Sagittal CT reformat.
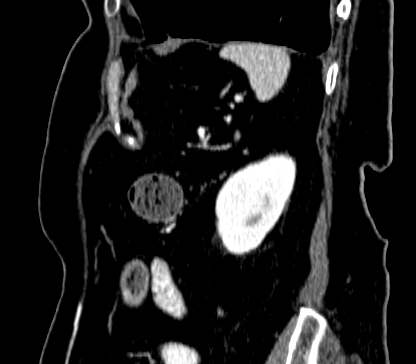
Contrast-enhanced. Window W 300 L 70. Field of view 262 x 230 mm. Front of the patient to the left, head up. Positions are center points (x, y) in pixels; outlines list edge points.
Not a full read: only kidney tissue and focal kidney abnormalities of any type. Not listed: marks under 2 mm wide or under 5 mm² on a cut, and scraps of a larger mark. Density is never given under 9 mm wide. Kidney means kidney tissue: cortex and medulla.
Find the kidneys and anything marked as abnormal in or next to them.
Left kidney tissue: outline (270, 157) (289, 157) (291, 159) (295, 167) (292, 190) (272, 228) (262, 240) (255, 247) (246, 250) (240, 254) (234, 254) (227, 247) (224, 242) (224, 237) (220, 235) (218, 228) (218, 215) (216, 205) (219, 199) (219, 195) (223, 191) (222, 189) (229, 179) (239, 171) (242, 171) (250, 164) (261, 164).
The left kidney shows no marked focal lesion here.